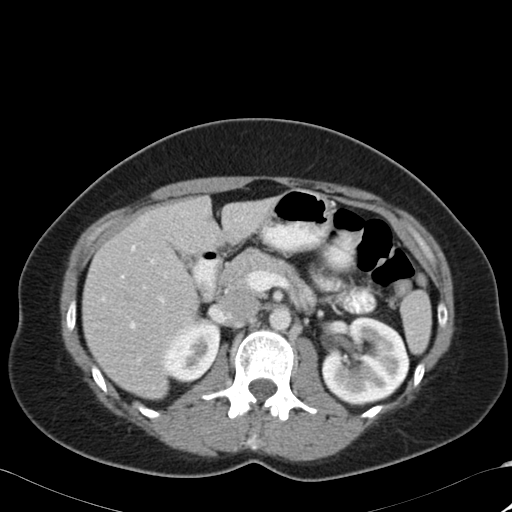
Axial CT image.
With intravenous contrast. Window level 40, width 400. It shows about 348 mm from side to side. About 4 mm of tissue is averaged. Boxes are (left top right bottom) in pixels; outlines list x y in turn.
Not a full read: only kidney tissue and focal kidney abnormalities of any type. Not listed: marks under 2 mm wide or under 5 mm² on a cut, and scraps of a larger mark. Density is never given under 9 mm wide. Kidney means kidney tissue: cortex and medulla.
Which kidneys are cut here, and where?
Right kidney (162 321 222 383), at the level of its upper pole. Left kidney tissue: (321 316 411 405); the slice crosses its interpolar region.
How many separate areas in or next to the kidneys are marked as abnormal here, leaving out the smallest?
None.
No focal lesion is recorded in either kidney on this cut.